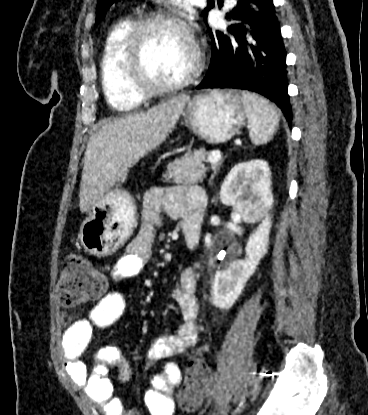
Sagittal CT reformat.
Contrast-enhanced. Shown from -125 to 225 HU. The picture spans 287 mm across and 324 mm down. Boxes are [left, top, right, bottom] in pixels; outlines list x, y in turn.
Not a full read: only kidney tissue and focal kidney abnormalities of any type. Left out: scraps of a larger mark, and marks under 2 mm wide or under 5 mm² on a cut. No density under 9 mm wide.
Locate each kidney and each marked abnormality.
The left renal parenchyma is at [209, 157, 276, 312].
No focal abnormality is marked in the left kidney on this image.